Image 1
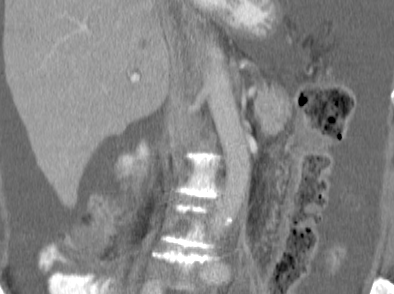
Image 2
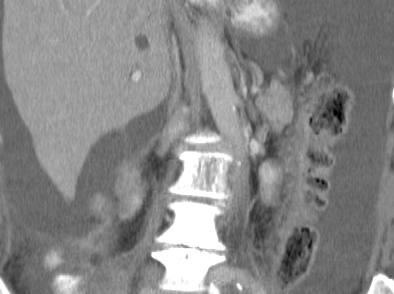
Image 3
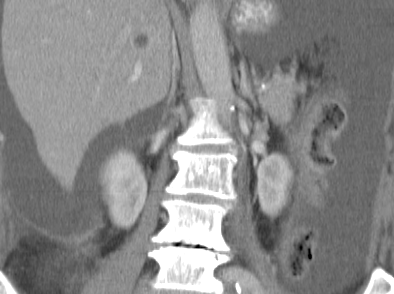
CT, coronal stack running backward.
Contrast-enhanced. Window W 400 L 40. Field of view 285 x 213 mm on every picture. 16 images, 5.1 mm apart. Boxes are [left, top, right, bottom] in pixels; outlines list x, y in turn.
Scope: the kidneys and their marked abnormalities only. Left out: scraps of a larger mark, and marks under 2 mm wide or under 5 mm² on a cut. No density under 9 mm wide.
Left kidney: first seen on image 2. Right kidney: first seen on image 2. On image 2, right kidney [125, 185, 142, 215] and left kidney [259, 161, 279, 203]. Images 1 to 3: no focal abnormality recorded.
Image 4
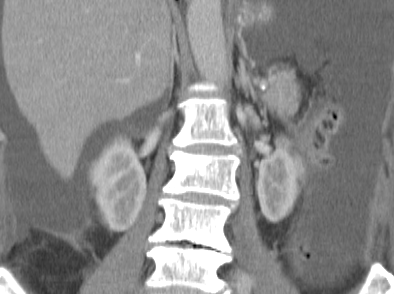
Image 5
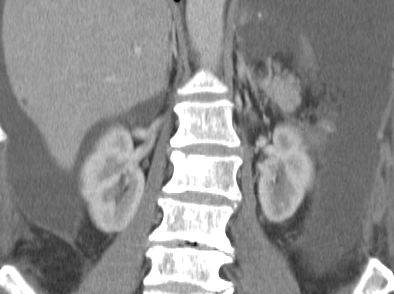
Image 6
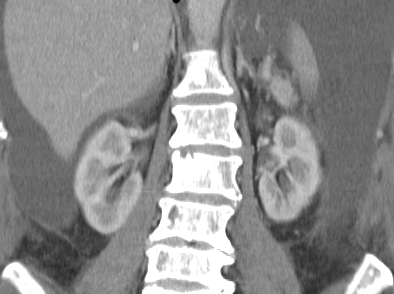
On image 4, right kidney [89, 136, 148, 236] and left kidney [255, 137, 302, 224]. No focal abnormality is marked on images 4 to 6.
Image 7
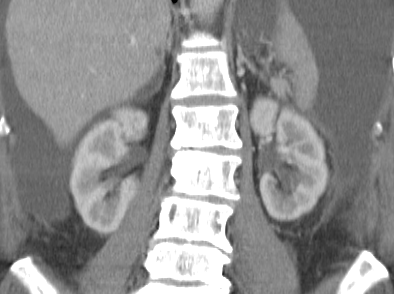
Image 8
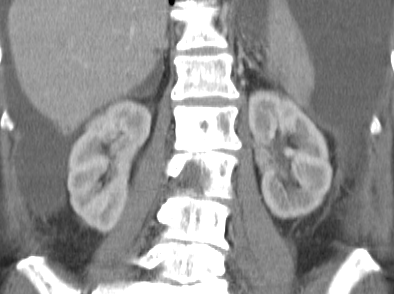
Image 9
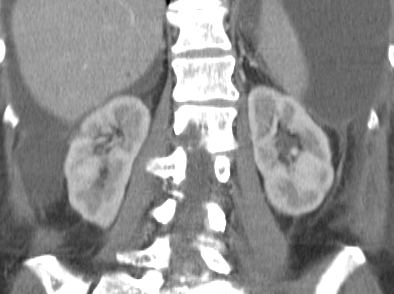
On image 7, right kidney [68, 107, 148, 238] and left kidney [250, 97, 329, 223]. No focal abnormality is marked on images 7 to 9.
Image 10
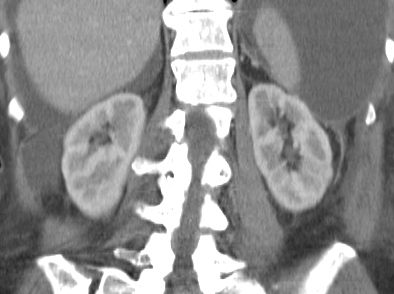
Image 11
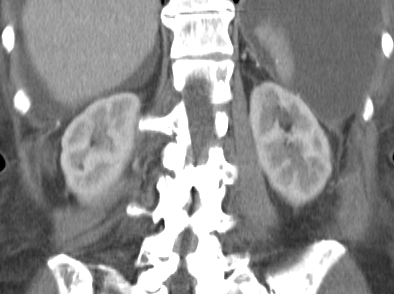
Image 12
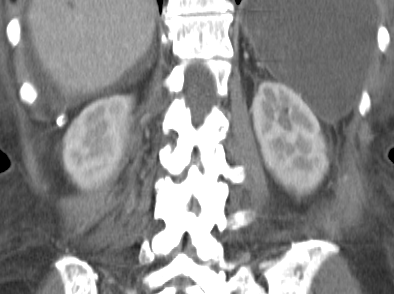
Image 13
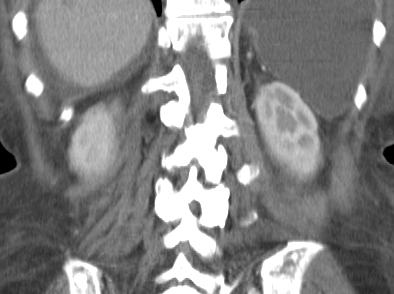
On image 12, right kidney [60, 93, 134, 194] and left kidney [251, 81, 330, 195]. No focal abnormality is marked on images 10 to 13. The right kidney ends on image 13.
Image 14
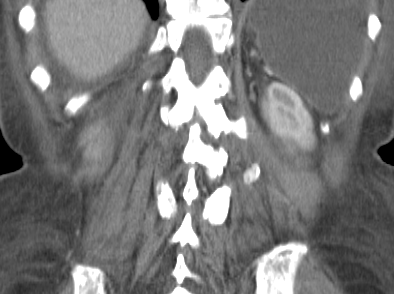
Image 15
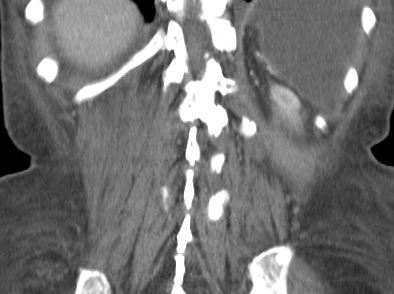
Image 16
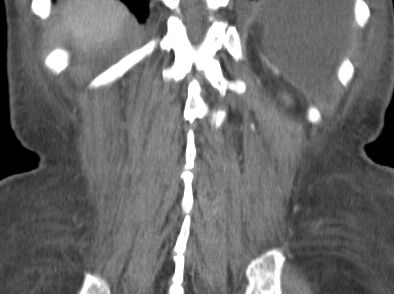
Image 15: left kidney [269, 84, 301, 128]. No focal abnormality is marked on images 14 to 16. Left kidney: last seen on image 15.
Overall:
Right kidney: about 11 cm long, about 150 mL of kidney tissue, no marked focal abnormalities.
The left kidney measures about 11.5 cm from pole to pole (tissue volume about 150 mL), with no marked focal abnormalities.